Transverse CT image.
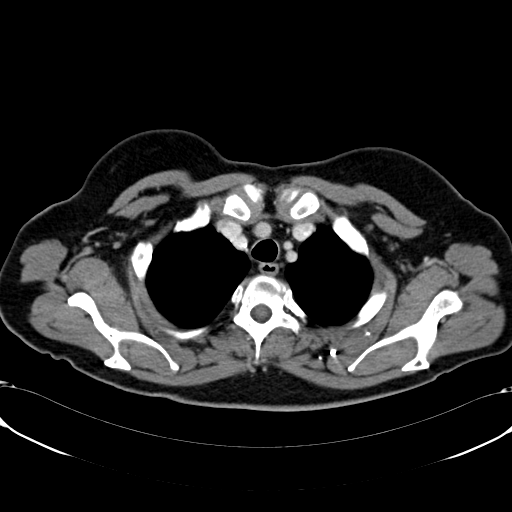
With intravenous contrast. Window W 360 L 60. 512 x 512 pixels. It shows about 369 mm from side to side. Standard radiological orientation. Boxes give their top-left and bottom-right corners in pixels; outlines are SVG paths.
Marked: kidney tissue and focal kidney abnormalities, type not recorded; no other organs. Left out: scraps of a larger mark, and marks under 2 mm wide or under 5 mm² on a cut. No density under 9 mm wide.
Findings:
No kidney is on this slice, which lies roughly 22 cm above the level of the kidneys.